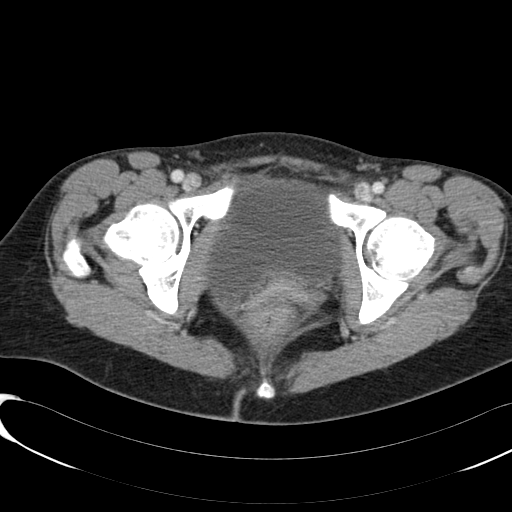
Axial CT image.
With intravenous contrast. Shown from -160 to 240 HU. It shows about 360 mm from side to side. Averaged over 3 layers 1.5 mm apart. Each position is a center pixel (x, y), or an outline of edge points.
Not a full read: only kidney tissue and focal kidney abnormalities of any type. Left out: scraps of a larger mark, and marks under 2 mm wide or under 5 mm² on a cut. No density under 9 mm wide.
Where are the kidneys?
This slice is about 17 cm below the level of the kidneys and shows no kidney.
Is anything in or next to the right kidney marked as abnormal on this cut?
No.
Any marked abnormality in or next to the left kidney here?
No.